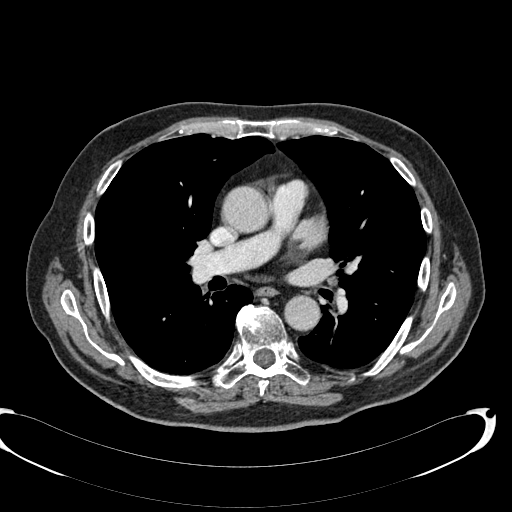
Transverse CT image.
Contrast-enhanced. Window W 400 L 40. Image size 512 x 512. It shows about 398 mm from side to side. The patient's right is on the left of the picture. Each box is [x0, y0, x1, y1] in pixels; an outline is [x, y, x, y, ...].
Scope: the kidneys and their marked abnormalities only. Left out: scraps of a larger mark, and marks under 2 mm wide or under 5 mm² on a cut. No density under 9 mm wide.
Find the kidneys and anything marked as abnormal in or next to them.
This slice is about 14 cm above the level of the kidneys and shows no kidney.